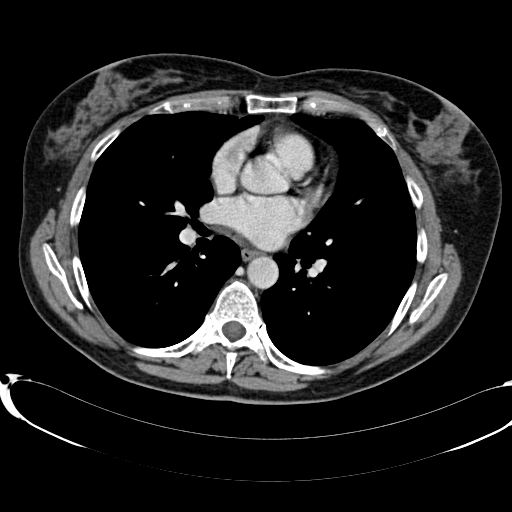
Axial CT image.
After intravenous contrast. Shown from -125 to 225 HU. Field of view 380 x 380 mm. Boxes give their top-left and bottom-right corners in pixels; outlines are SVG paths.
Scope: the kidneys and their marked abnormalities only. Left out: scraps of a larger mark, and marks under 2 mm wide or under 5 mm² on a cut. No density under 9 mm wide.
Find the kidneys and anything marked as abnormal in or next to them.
No kidney is on this slice, which lies about 15 cm above the level of the kidneys.